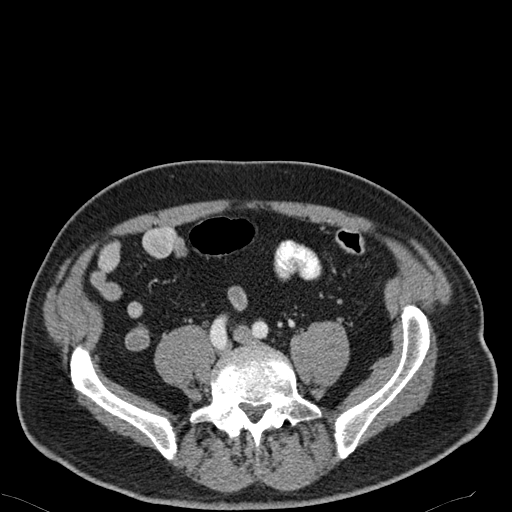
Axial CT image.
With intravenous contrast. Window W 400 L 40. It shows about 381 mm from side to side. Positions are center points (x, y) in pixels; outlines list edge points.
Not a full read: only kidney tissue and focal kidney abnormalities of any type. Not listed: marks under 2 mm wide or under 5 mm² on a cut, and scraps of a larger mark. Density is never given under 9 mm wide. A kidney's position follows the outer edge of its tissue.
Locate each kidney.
This slice is about 7 cm below the level of the kidneys and shows no kidney.
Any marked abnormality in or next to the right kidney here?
No.
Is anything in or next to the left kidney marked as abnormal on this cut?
No.